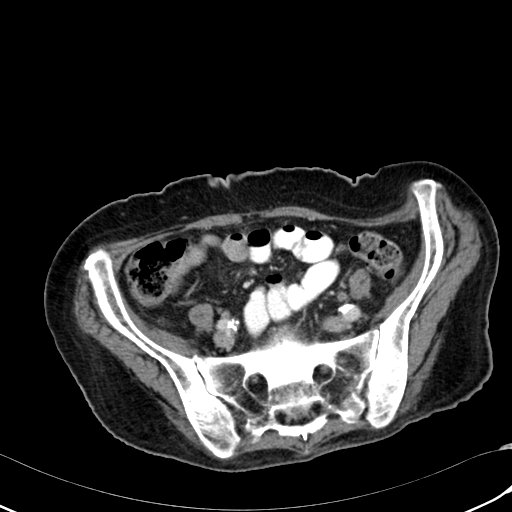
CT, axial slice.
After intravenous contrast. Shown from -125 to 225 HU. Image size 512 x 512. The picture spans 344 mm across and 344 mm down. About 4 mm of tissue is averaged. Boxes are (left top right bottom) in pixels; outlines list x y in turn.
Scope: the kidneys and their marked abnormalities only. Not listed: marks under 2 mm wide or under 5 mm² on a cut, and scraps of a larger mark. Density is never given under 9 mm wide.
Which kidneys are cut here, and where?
No kidney is on this slice, which lies about 7 cm below the level of the kidneys.
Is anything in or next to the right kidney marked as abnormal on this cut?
No.
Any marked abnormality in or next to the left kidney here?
No.